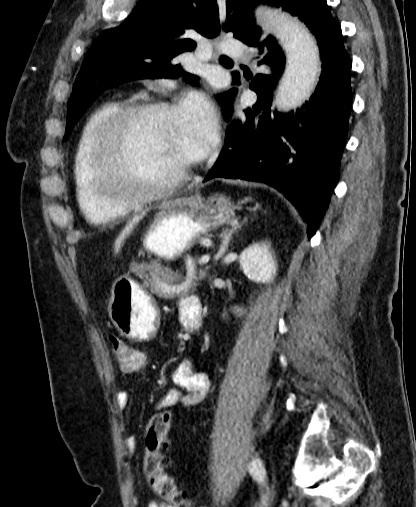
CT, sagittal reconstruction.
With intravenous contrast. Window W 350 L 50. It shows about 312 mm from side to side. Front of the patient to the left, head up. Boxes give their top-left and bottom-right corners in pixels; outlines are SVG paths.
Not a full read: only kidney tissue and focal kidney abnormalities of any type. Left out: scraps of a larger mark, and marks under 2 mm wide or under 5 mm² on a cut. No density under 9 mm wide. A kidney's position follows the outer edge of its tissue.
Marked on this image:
Left kidney tissue: outline M262 242H267L268 246L273 251V254L277 262V272L273 279L265 283H259L253 281L245 275L240 264V257L247 247Z.
No abnormality is recorded in the left kidney on this cut.